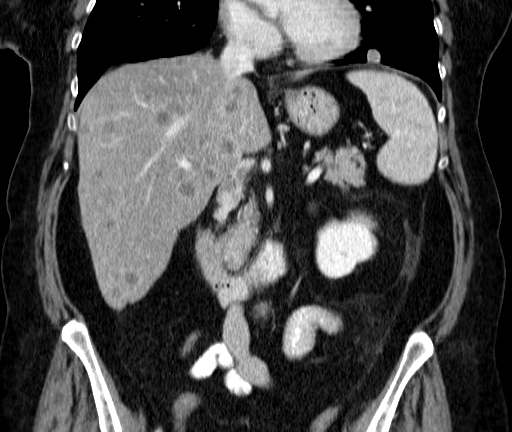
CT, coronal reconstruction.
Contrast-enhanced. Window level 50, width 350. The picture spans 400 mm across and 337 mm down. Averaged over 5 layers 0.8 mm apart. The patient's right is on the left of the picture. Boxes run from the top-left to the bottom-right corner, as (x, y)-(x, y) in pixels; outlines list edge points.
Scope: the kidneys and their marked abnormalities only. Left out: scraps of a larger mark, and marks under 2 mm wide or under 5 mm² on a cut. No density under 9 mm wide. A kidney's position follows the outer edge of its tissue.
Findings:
The right kidney is not seen on this cut. The left renal parenchyma is at (315, 217)-(376, 280).
The left kidney shows no marked focal lesion here.